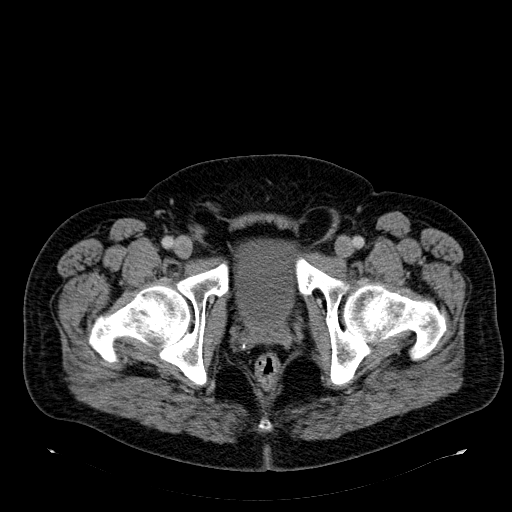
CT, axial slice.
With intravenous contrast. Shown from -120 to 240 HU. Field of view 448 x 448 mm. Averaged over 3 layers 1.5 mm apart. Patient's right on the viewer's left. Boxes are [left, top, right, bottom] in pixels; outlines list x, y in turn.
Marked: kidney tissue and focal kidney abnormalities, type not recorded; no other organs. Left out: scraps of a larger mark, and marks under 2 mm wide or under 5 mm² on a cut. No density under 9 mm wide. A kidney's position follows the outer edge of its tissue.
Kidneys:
This slice is roughly 22 cm below the level of the kidneys and shows no kidney.